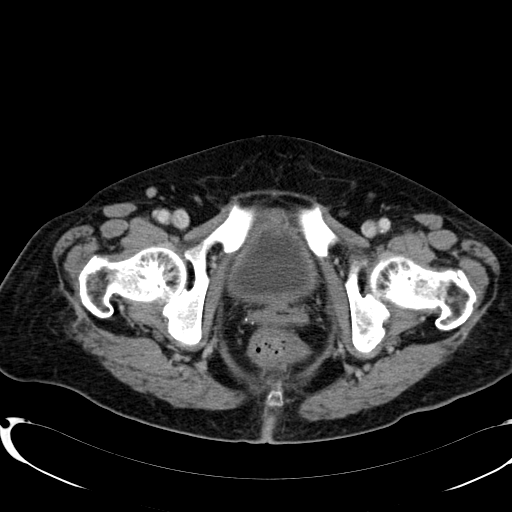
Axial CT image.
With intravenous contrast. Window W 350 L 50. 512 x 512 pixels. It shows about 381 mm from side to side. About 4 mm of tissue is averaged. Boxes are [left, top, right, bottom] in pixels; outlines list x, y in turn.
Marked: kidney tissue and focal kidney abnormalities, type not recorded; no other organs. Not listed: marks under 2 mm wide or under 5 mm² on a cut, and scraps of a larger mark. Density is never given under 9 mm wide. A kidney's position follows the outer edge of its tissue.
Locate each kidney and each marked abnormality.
This slice is roughly 17 cm below the level of the kidneys and shows no kidney.